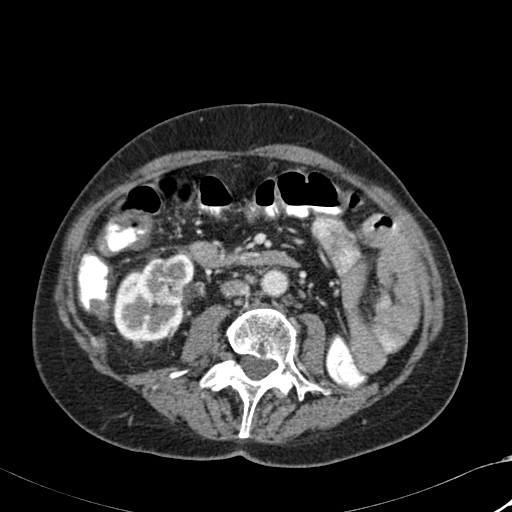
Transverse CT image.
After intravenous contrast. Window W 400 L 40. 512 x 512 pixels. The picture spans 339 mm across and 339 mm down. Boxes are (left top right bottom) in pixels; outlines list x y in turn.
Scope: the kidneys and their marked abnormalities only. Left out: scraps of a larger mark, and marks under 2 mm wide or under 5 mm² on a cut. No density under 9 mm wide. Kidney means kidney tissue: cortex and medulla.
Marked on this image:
The right renal parenchyma is at (114 252 196 345); the slice crosses its lower pole. The left kidney is not seen on this cut.
The right kidney shows no marked focal abnormality here.